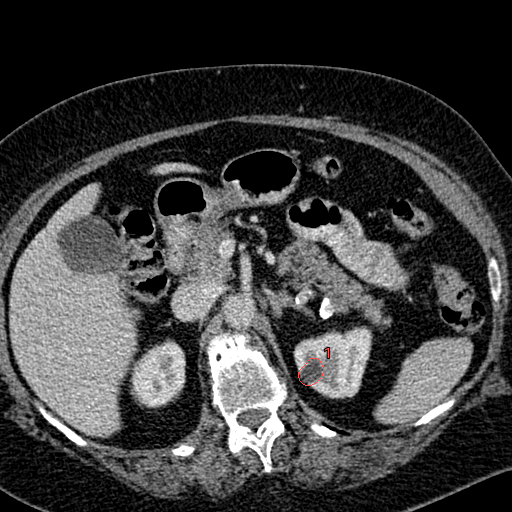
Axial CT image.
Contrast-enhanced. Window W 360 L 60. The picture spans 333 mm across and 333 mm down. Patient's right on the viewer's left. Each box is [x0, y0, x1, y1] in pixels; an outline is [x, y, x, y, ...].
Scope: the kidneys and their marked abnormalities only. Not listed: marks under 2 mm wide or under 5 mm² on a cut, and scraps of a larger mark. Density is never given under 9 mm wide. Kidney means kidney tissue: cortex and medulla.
Right kidney [127, 339, 187, 409], cut through its upper third. Left kidney tissue: outline [357, 327, 367, 327, 369, 329, 369, 331, 372, 334, 372, 344, 371, 354, 369, 355, 369, 361, 367, 362, 366, 367, 364, 368, 363, 380, 361, 381, 361, 386, 357, 394, 353, 395, 352, 397, 331, 398, 321, 394, 320, 392, 315, 391, 311, 384, 320, 377, 322, 368, 317, 360, 311, 360, 301, 372, 298, 371, 297, 362, 295, 361, 294, 355, 295, 347, 301, 341, 308, 340, 309, 338, 316, 338, 326, 334, 345, 335, 347, 332, 353, 331], cut through its upper third.
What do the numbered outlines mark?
1. Focal lesion of the left kidney, medial part, 17 mm, attenuation near 10 HU, near water density, hypodense to the adjacent parenchyma (110 HU).